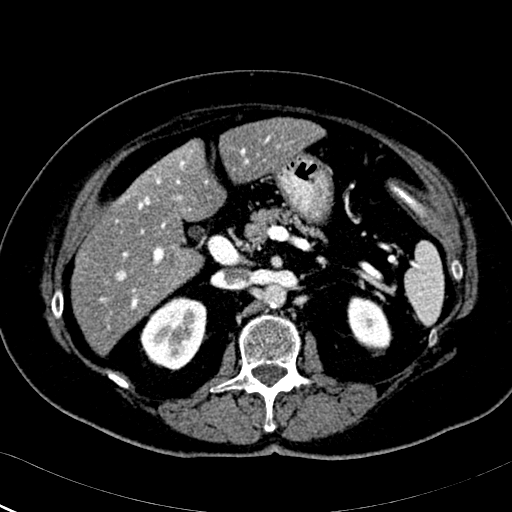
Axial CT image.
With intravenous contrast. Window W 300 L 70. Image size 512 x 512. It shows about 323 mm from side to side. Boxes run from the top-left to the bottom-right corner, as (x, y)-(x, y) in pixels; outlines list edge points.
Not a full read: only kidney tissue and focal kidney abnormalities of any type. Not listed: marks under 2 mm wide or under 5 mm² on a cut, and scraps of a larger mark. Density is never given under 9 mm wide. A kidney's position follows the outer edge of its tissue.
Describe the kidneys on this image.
Right kidney tissue: outline (179, 299) (191, 300) (205, 308) (205, 332) (197, 352) (190, 360) (181, 367) (175, 369) (162, 367) (165, 365) (154, 361) (149, 357) (143, 345) (143, 335) (149, 321) (168, 304); the slice crosses its upper third. Left kidney tissue: outline (353, 300) (368, 301) (379, 308) (384, 316) (387, 326) (388, 337) (386, 344) (373, 346) (361, 341) (358, 338) (351, 325) (350, 308), at the level of its upper third.
No lesion is recorded in either kidney on this cut.